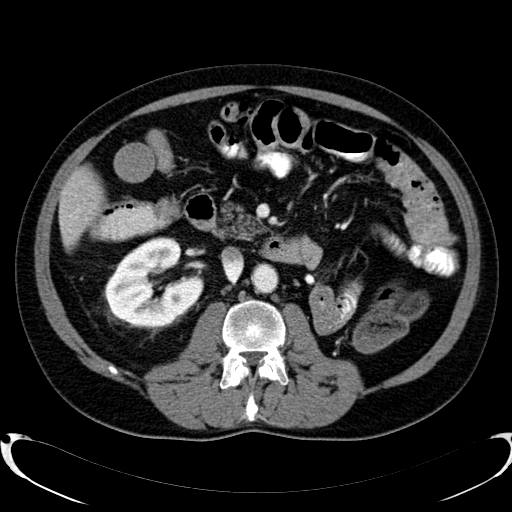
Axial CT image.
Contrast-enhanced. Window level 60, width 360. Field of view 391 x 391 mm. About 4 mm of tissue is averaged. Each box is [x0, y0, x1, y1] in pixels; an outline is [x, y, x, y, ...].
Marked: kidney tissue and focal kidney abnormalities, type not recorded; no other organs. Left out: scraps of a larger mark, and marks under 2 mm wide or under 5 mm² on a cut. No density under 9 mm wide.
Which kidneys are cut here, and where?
The right renal parenchyma is at [104, 237, 205, 329], at the level of its mid portion. The left kidney is absent.
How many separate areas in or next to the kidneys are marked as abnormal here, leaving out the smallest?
None to list on this cut.